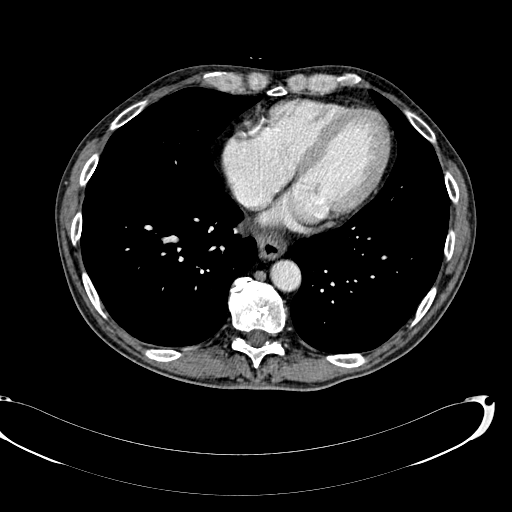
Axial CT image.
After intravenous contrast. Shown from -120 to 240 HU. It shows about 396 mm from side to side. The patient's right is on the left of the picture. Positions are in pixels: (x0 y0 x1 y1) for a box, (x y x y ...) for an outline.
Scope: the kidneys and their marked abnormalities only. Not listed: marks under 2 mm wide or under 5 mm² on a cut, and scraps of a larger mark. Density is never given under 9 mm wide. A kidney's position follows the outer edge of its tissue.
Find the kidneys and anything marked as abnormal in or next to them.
No kidney is on this slice, which lies roughly 7 cm above the level of the kidney.